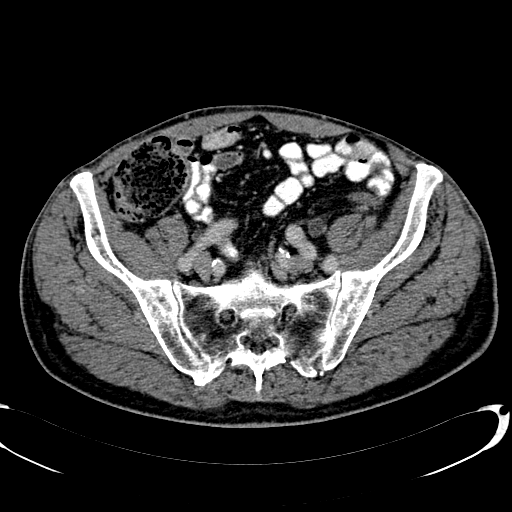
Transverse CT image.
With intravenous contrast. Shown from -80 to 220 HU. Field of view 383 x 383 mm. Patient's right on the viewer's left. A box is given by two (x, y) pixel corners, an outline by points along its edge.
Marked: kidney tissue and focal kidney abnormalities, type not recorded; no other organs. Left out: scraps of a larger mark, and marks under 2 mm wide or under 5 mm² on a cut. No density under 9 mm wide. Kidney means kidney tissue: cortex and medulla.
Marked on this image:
The slice lies below the level of the kidneys, by about 3 cm; no kidney tissue is cut.